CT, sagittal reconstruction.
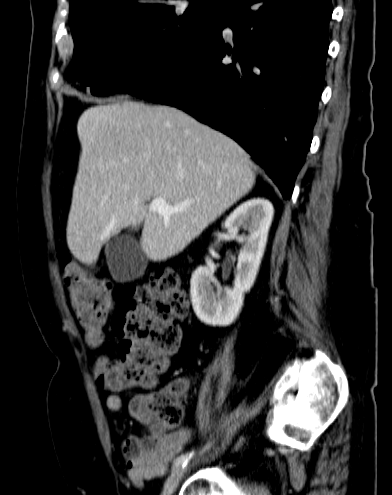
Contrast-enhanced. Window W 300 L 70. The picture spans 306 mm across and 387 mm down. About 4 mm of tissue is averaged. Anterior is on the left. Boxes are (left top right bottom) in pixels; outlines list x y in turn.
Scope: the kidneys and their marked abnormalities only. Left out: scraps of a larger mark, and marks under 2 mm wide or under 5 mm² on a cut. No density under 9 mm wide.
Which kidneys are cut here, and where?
The right renal parenchyma is at (188 195 276 328).
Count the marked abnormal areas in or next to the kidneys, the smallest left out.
None.
No focal abnormality is marked in the right kidney on this image.